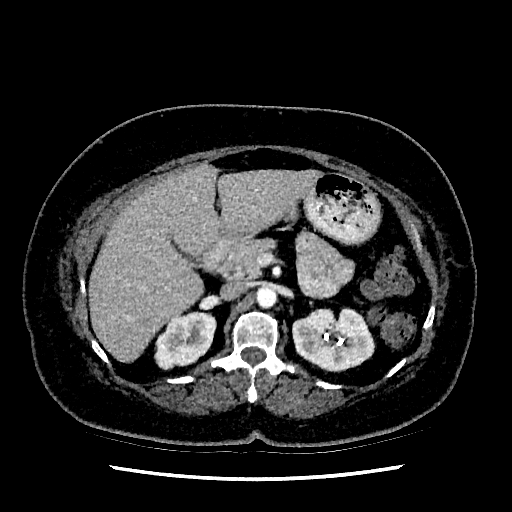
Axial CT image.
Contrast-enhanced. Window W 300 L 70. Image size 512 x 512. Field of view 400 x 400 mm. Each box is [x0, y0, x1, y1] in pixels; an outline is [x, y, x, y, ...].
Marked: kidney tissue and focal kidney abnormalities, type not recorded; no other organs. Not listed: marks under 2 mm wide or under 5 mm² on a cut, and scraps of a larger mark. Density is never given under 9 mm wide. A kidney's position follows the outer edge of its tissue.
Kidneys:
Right kidney tissue: outline [193, 312, 210, 313, 207, 315, 214, 317, 216, 321, 216, 329, 214, 337, 212, 338, 210, 348, 207, 350, 204, 356, 202, 356, 192, 364, 183, 366, 176, 364, 170, 367, 169, 369, 160, 367, 157, 364, 155, 358, 157, 338, 164, 331, 166, 326, 174, 317, 186, 316, 189, 313], cut through its upper third. Left kidney tissue: outline [317, 308, 328, 308, 333, 312, 334, 316, 330, 328, 325, 330, 320, 335, 320, 341, 325, 346, 329, 347, 344, 347, 347, 345, 346, 338, 338, 332, 340, 311, 343, 308, 348, 308, 349, 310, 356, 311, 359, 315, 361, 315, 366, 323, 367, 328, 369, 329, 372, 339, 374, 340, 374, 352, 372, 353, 372, 356, 369, 360, 367, 360, 364, 364, 349, 367, 348, 369, 340, 371, 330, 371, 312, 364, 310, 361, 302, 357, 297, 352, 296, 347, 294, 346, 292, 325, 294, 321, 304, 319].
No focal abnormality is marked in either kidney on this image.